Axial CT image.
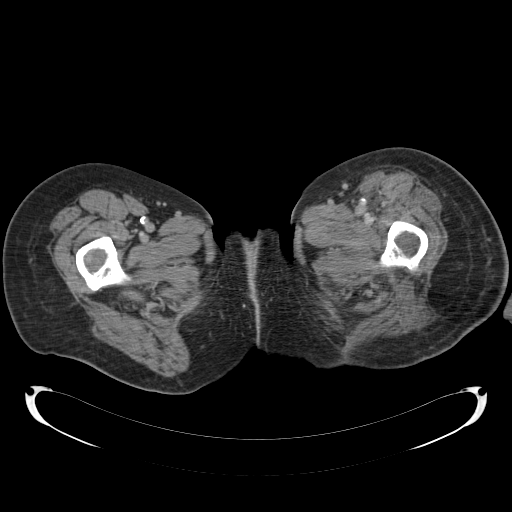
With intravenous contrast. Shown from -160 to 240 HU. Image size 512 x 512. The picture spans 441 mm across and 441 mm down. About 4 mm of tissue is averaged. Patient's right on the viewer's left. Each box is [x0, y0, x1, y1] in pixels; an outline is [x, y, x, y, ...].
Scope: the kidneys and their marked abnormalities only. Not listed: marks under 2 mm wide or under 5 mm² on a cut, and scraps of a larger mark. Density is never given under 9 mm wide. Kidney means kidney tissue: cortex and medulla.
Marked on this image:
No kidney is on this slice, which lies roughly 19 cm below the level of the kidneys.